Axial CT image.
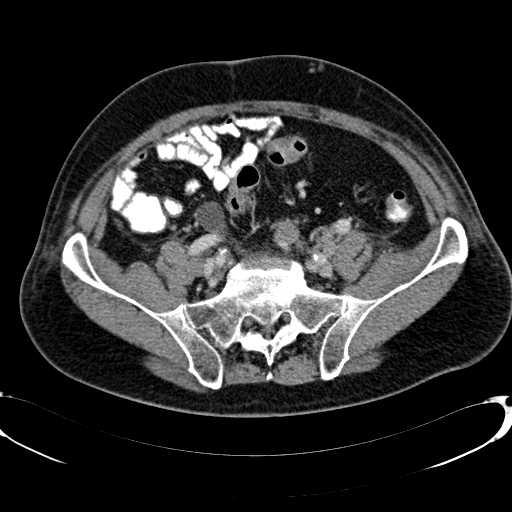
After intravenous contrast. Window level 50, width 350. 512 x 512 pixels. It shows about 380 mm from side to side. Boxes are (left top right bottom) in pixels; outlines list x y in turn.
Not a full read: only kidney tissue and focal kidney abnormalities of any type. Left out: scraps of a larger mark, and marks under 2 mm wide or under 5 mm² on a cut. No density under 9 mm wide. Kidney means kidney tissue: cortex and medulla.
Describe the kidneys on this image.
This slice is about 7 cm below the level of the kidneys and shows no kidney.